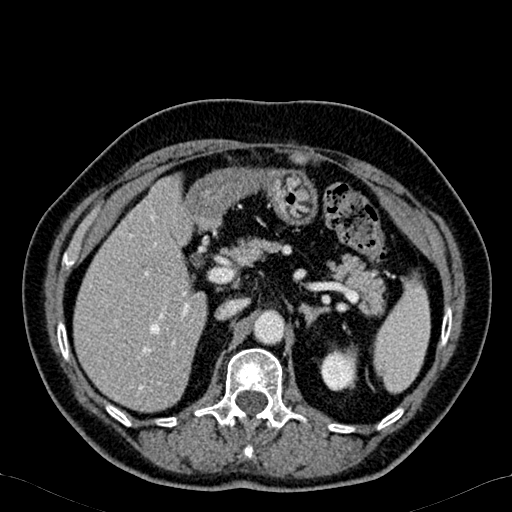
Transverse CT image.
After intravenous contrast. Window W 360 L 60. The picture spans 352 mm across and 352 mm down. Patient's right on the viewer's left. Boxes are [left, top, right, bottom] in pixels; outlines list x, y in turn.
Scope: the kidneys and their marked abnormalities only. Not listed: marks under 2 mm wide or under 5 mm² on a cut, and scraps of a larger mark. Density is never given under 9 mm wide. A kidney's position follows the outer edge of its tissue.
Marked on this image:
The right kidney is not seen on this cut. Left kidney tissue: outline [333, 353, 340, 353, 349, 356, 353, 363, 354, 375, 352, 382, 348, 386, 341, 389, 330, 388, 325, 383, 322, 376, 322, 369, 324, 362], at the level of its upper pole.